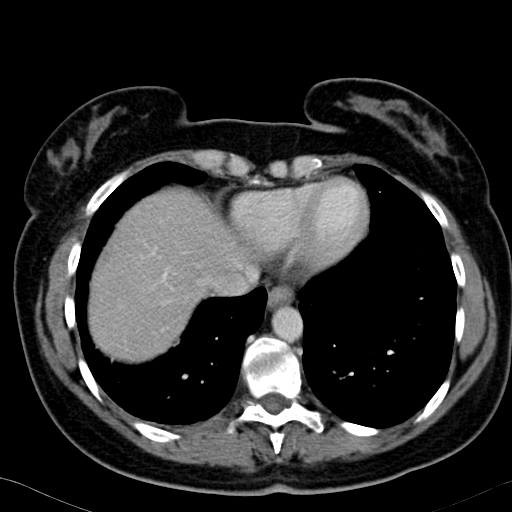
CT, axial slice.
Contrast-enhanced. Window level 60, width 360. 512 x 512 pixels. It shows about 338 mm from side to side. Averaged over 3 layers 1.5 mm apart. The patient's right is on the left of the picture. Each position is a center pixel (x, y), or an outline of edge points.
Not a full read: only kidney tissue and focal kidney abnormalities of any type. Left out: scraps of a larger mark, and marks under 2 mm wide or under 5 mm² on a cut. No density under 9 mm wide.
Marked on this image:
This slice is about 3 cm above the level of the kidneys and shows no kidney.